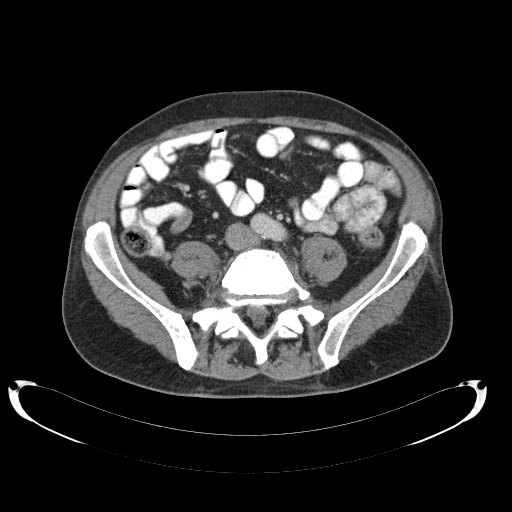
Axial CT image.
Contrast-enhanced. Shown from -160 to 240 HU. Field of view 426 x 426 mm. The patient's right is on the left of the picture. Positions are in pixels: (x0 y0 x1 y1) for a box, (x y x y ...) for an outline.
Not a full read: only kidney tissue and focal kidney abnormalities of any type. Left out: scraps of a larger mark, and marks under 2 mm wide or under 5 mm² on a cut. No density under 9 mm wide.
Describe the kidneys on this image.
The slice lies below the level of the kidneys, by roughly 4 cm; no kidney tissue is cut.